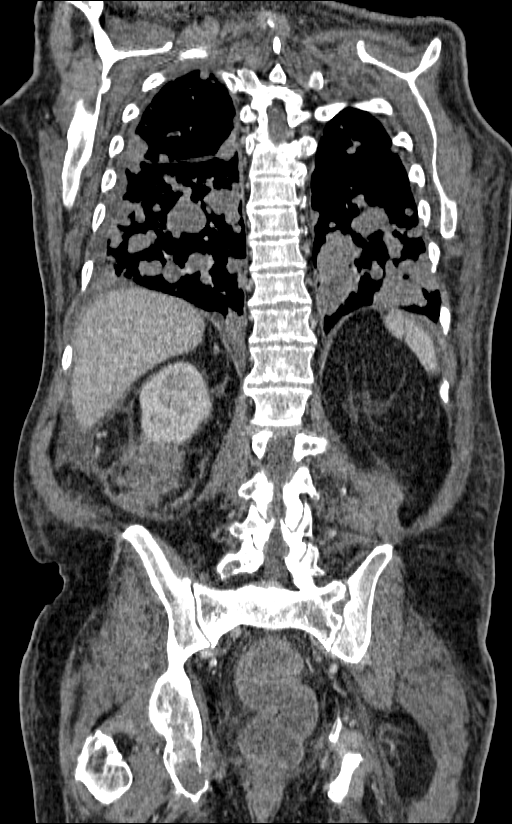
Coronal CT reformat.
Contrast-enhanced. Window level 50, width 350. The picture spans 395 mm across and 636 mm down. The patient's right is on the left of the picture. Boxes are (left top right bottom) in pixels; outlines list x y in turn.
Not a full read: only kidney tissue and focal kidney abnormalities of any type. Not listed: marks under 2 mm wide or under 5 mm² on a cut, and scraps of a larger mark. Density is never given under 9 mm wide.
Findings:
Right kidney tissue: in two parts, outline (107 476 111 478 116 479 113 483 114 484 117 484 121 488 128 488 128 490 126 492 109 492 106 493 104 489 111 481) and outline (172 362 189 362 201 372 202 378 204 380 210 397 210 416 203 421 198 431 186 443 183 443 176 447 149 445 149 442 147 443 148 445 145 445 141 443 139 438 143 434 143 429 141 424 143 413 140 406 141 387 163 367). No left kidney on this image.
| Finding | Site and notes | Size | Density | Location |
|---|---|---|---|---|
| lesion, right kidney | - | 71 mm | average density 30 HU | outline (138 443 144 443 146 445 163 445 165 447 176 447 179 451 183 451 186 453 186 462 179 465 177 472 174 474 182 479 180 484 172 485 173 486 175 486 175 490 158 491 159 492 161 492 161 497 164 502 174 506 178 504 182 498 185 496 190 496 181 506 183 508 186 509 155 510 153 508 151 508 150 508 154 511 165 515 160 515 158 517 147 517 145 519 141 519 134 513 117 507 113 501 107 496 107 492 124 492 129 489 119 488 118 486 113 484 115 480 113 478 110 478 105 474 101 474 111 470 112 469 110 467 113 464 113 461 115 461 118 458 118 455 120 453 126 453 131 449 134 449) |